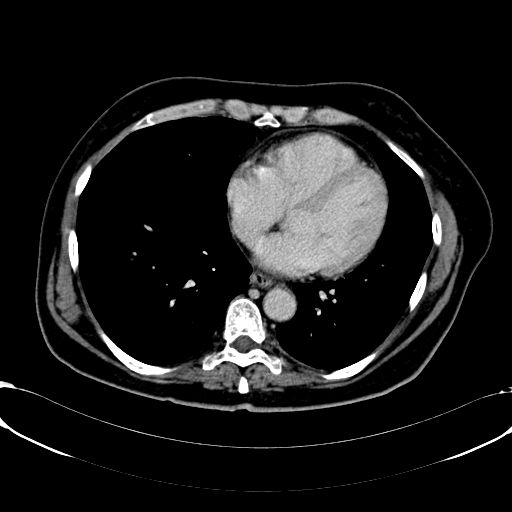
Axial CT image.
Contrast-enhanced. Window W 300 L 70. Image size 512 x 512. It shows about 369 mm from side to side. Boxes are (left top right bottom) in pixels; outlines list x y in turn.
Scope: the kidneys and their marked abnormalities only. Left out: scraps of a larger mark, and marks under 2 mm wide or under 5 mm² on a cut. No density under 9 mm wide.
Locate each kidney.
The slice lies above the level of the kidneys, by about 9 cm; no kidney tissue is cut.
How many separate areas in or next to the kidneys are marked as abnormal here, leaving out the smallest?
None.